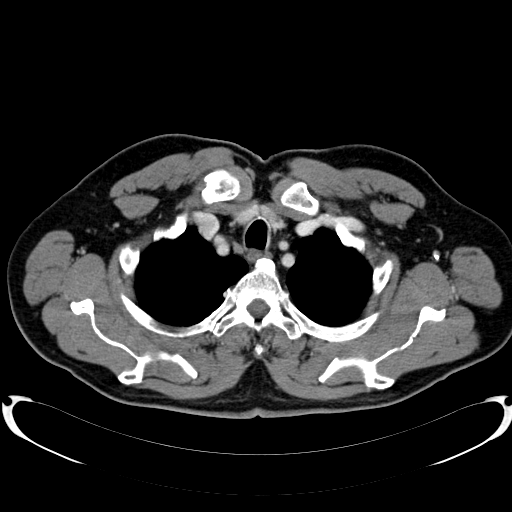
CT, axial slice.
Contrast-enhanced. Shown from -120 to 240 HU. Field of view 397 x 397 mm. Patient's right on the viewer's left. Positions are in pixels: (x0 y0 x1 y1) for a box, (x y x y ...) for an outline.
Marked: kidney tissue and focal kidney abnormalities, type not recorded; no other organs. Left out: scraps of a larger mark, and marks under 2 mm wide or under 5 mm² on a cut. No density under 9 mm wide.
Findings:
No kidney is on this slice, which lies about 25 cm above the level of the kidneys.